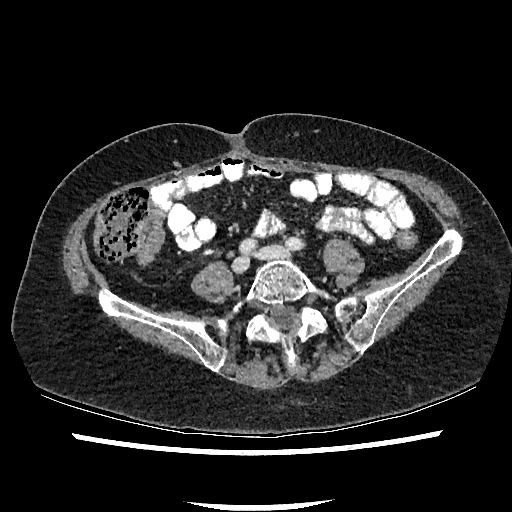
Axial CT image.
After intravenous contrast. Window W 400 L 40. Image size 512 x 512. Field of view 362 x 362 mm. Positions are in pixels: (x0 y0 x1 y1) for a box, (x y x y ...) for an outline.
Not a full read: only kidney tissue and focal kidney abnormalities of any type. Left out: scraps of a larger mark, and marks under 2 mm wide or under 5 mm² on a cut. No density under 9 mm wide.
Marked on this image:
This slice is roughly 3 cm below the level of the kidneys and shows no kidney.